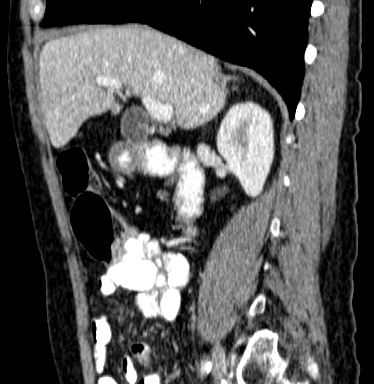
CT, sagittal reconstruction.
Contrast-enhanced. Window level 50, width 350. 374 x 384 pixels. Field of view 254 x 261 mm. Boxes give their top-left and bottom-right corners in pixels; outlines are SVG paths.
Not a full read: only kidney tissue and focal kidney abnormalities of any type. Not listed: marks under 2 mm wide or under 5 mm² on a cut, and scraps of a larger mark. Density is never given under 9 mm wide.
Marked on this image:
Right kidney x1=215 y1=100 x2=277 y2=198.
No focal abnormality is marked in the right kidney on this image.